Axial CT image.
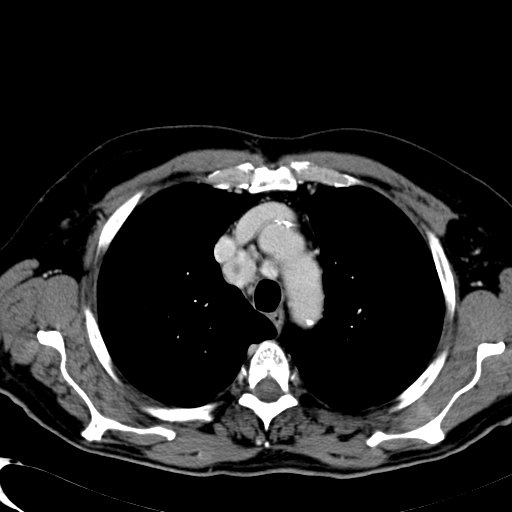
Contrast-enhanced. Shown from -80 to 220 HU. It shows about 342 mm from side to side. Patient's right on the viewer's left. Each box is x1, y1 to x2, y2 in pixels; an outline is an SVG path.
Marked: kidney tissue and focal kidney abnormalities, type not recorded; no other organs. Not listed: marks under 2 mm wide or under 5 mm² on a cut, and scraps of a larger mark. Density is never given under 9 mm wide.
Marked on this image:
The slice lies above the level of the kidneys, by about 21 cm; no kidney tissue is cut.